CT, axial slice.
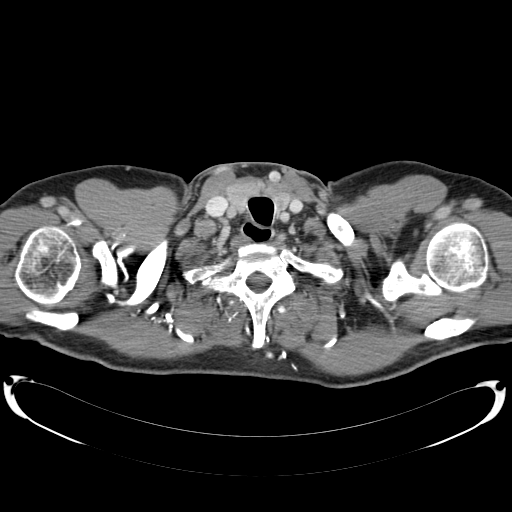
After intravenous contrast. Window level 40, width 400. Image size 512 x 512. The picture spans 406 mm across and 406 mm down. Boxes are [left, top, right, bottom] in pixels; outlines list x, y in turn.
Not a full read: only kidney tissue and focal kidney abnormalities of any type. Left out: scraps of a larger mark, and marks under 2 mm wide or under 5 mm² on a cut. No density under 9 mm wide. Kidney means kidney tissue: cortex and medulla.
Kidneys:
The slice lies above the level of the kidneys, by roughly 30 cm; no kidney tissue is cut.